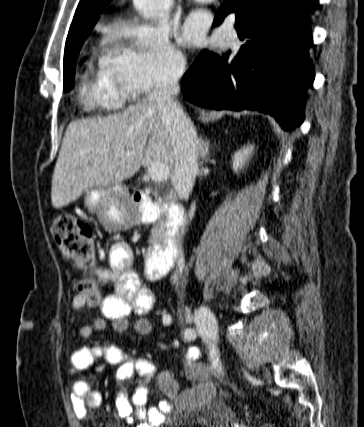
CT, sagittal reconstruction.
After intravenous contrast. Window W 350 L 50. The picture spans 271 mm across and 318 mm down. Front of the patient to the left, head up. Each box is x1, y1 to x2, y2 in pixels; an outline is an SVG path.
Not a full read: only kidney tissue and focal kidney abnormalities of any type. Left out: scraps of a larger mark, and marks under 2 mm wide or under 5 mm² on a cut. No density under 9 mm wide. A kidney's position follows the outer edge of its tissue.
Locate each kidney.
Right kidney x1=229 y1=143 x2=257 y2=173.
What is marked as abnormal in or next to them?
No focal abnormality is recorded in the right kidney on this cut.